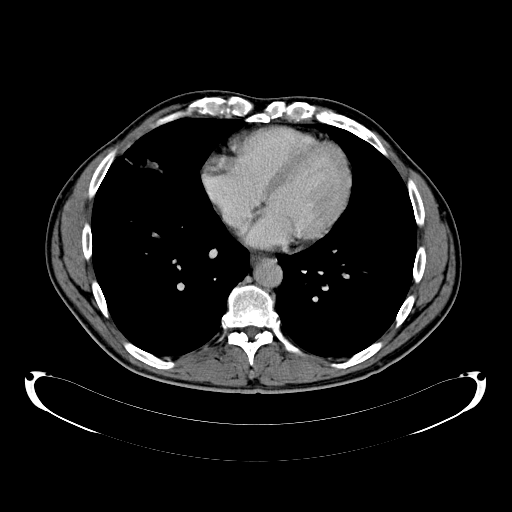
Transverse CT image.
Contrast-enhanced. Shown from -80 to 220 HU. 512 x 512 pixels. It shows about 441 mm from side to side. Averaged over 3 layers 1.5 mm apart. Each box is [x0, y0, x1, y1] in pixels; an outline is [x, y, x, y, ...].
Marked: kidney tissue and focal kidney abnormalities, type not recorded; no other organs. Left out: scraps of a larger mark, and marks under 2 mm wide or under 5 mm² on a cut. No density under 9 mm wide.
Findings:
No kidney is on this slice, which lies roughly 10 cm above the level of the kidneys.